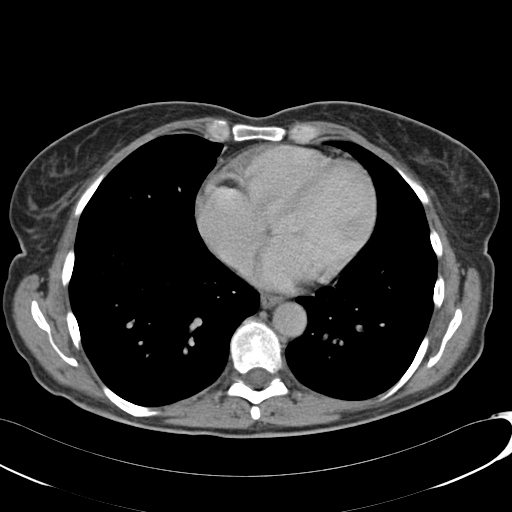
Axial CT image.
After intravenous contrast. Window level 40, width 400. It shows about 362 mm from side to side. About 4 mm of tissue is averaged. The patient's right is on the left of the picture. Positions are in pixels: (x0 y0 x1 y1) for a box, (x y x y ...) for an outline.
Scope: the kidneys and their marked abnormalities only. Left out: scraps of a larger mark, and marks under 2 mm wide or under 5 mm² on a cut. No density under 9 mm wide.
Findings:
The slice lies above the level of the kidneys, by about 6 cm; no kidney tissue is cut.